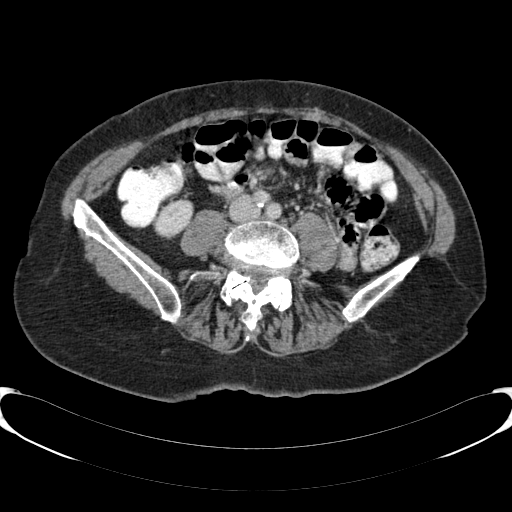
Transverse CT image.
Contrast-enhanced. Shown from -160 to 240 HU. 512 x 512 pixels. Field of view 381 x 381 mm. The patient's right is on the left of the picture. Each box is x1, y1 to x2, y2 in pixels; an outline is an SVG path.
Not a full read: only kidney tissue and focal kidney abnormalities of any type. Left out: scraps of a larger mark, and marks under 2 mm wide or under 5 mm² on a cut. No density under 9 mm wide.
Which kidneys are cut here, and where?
Right kidney tissue: outline M180 201L190 202L193 205L192 216L188 226L185 229L170 236L169 235L161 236L157 234L155 231V226L160 214L168 205Z, at the level of its lower third. No left kidney on this image.
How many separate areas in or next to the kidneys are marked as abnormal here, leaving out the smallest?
None.
No focal abnormality is marked in the right kidney on this image.